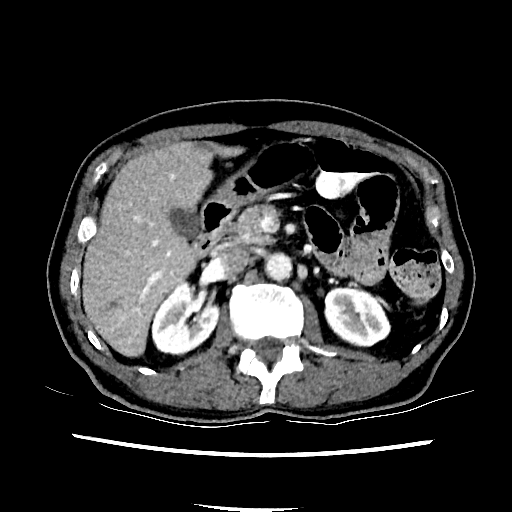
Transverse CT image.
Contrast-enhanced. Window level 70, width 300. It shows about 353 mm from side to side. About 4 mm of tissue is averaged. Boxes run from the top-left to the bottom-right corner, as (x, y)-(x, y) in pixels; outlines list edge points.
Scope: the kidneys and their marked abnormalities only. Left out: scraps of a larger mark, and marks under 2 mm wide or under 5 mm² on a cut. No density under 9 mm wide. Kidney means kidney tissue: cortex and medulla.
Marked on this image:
Right kidney tissue: (150, 281)-(221, 357), at the level of its middle third. Left kidney tissue: (323, 287)-(392, 349), cut through its lower third.
No focal abnormality is marked in either kidney on this image.